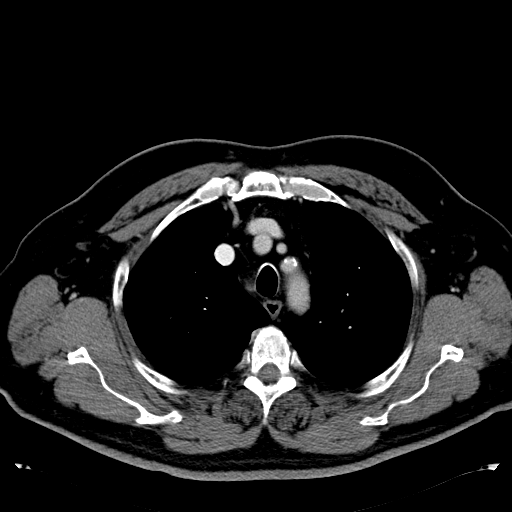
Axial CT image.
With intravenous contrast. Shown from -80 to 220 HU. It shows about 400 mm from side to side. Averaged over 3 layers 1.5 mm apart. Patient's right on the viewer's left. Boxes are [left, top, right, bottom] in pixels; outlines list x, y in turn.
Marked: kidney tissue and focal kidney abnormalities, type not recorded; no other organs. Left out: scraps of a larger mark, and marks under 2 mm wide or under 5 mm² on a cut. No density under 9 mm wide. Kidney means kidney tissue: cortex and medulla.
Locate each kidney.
This slice is about 21 cm above the level of the kidneys and shows no kidney.
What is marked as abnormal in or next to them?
None.